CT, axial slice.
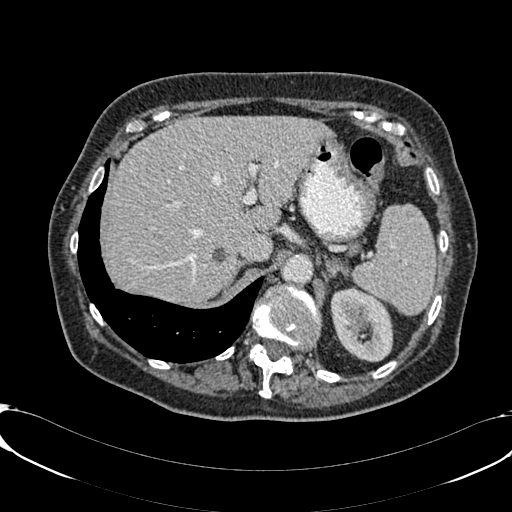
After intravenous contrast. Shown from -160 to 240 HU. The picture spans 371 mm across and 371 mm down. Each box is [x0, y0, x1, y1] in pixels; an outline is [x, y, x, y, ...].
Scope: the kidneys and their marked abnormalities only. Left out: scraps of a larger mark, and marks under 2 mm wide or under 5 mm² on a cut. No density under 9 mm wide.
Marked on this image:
No right kidney on this image. The left renal parenchyma is at [329, 286, 395, 365]; the slice crosses its upper third.
The left kidney shows no marked lesion here.